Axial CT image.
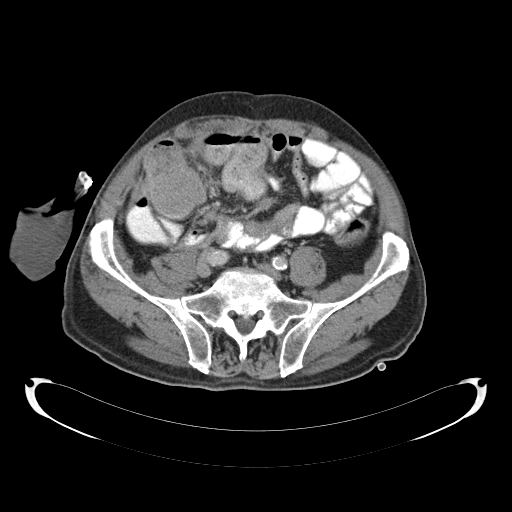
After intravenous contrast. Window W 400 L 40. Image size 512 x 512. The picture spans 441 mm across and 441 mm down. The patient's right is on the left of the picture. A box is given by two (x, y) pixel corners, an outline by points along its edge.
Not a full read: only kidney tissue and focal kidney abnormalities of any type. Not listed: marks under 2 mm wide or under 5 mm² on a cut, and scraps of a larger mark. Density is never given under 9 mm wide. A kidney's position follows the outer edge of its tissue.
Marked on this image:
No kidney is on this slice, which lies roughly 3 cm below the level of the kidneys.